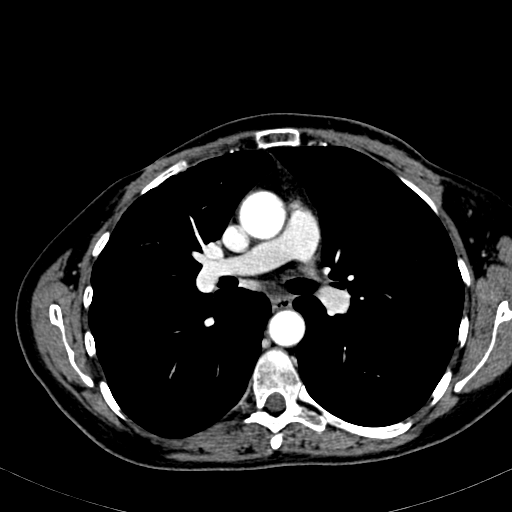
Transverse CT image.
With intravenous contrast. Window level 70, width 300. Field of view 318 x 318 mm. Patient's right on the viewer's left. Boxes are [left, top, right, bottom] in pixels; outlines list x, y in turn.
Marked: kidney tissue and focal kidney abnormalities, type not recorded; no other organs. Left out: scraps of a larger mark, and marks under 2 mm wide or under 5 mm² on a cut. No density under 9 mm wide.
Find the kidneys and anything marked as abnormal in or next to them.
This slice is roughly 14 cm above the level of the kidneys and shows no kidney.